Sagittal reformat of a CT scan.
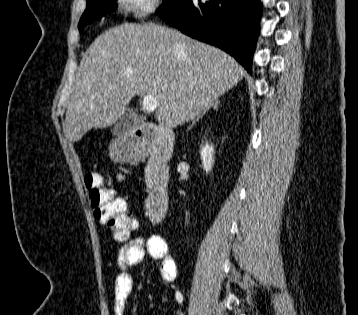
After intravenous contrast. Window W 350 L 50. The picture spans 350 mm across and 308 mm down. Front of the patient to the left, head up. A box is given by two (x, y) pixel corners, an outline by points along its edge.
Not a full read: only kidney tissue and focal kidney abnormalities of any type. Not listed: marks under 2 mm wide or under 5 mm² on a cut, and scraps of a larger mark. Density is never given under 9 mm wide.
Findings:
Right kidney tissue: outline (206, 146) (214, 149) (214, 167) (211, 170) (205, 170) (202, 166) (203, 156) (201, 152).
No focal abnormality is marked in the right kidney on this image.